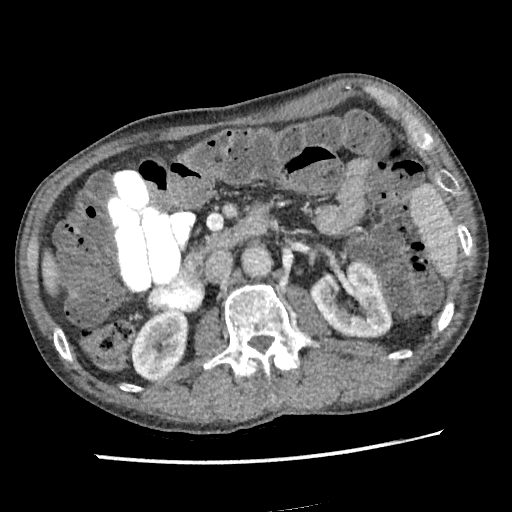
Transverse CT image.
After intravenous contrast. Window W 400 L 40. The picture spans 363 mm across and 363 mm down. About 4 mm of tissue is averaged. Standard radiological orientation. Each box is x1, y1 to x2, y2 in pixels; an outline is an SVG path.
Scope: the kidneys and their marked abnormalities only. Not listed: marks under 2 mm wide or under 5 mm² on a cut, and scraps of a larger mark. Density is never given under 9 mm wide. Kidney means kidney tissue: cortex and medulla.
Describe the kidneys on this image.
Right kidney tissue: outline M166 312H181L183 315H182L187 319L186 346L184 348V355L178 364L165 376L159 379H147L137 371L135 366L134 367L133 346L140 331L152 319L160 315L161 313Z; the slice crosses its lower pole. Left kidney tissue: outline M354 264L365 265L375 275L380 286L382 295L388 307L389 315H391L392 317L391 326H389L382 334L376 337H354L336 329L325 319L315 301H313V297L311 296L312 287H314L321 280L325 278L336 279L340 284L337 296L342 305L353 315L362 312L364 304L350 286L349 269Z.
Right renal lesion, at x1=155 y1=343 x2=164 y2=354; seen only at its margin on this cut.
No lesion is recorded in the left kidney on this cut.